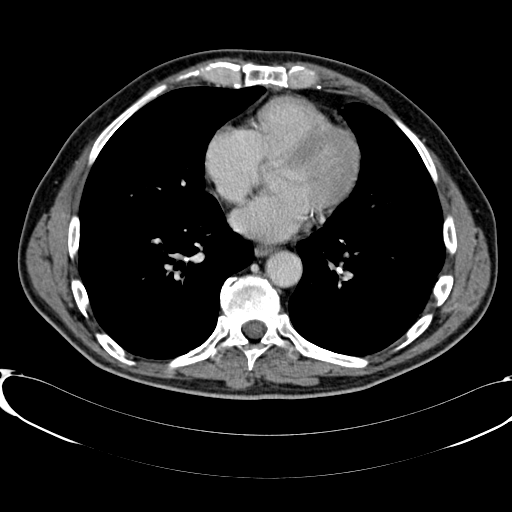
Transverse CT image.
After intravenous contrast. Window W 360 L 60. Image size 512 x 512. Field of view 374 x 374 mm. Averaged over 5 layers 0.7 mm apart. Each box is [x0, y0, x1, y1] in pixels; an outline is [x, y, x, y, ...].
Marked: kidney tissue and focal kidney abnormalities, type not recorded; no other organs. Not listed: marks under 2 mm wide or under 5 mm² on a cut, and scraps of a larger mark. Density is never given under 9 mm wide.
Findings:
This slice is about 9 cm above the level of the kidneys and shows no kidney.